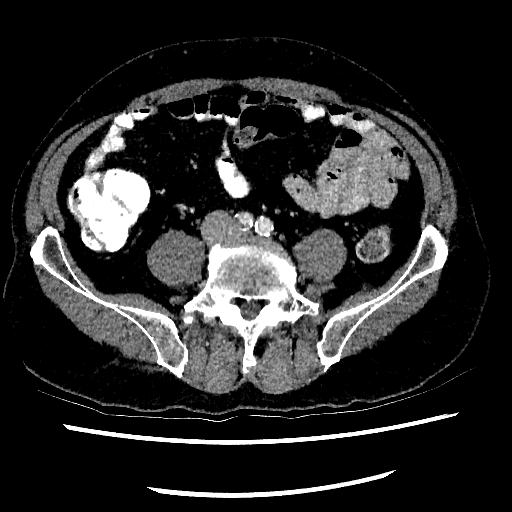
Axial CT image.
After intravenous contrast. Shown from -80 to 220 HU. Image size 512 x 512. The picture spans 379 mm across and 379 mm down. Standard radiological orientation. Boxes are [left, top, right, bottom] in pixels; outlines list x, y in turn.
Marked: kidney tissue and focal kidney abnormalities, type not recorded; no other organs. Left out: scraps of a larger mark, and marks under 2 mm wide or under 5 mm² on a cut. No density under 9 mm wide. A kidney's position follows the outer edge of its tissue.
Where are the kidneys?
The slice lies below the level of the kidneys, by roughly 6 cm; no kidney tissue is cut.
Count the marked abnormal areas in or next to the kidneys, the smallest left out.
None.